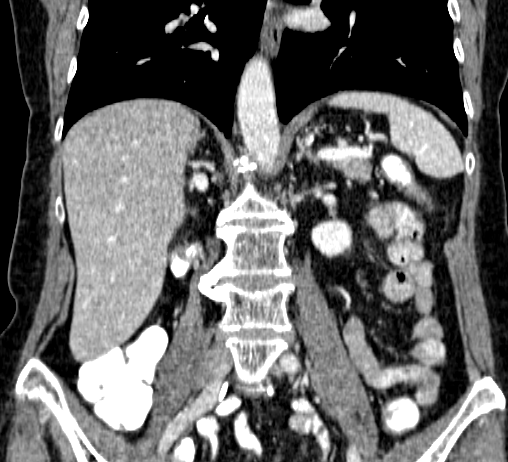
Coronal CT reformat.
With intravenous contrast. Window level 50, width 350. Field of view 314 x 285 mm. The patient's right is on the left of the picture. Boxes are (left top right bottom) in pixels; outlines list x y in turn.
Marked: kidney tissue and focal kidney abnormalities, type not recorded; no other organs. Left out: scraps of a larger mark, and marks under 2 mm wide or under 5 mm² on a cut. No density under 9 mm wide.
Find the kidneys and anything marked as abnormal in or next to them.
The right kidney is not seen on this cut. Left kidney (310 217 353 260).
No abnormality is recorded in the left kidney on this cut.